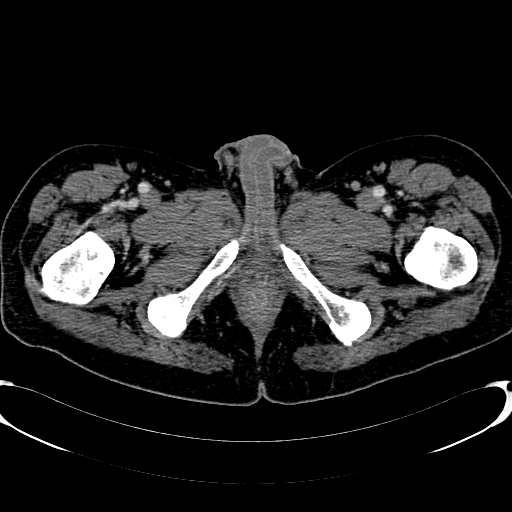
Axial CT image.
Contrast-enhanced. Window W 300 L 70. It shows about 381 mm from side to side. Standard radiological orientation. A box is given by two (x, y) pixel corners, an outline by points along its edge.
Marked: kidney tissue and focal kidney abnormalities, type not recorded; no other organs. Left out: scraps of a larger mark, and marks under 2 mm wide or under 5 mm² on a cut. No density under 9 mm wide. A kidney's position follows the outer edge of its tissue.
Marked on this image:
This slice is about 24 cm below the level of the kidneys and shows no kidney.